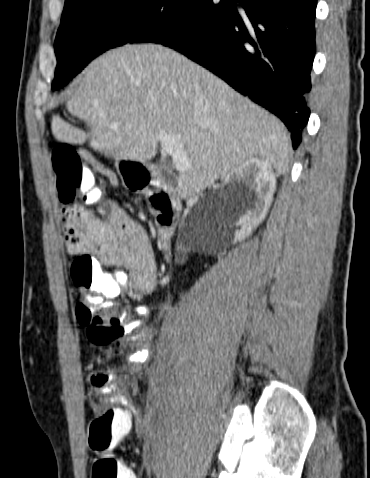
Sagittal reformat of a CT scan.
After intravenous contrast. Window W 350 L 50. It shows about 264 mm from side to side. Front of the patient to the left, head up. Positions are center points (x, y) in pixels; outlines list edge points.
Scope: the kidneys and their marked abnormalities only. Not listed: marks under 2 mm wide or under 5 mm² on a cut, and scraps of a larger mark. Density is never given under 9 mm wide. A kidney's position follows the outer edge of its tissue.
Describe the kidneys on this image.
Right kidney tissue: outline (248, 158) (266, 160) (276, 175) (276, 183) (266, 217) (259, 227) (248, 238) (242, 238) (240, 236) (239, 231) (239, 219) (242, 213) (253, 203) (254, 193) (249, 189) (244, 189) (244, 187) (240, 183) (224, 182) (226, 175) (233, 168) (246, 164).
No focal lesion is recorded in the right kidney on this cut.